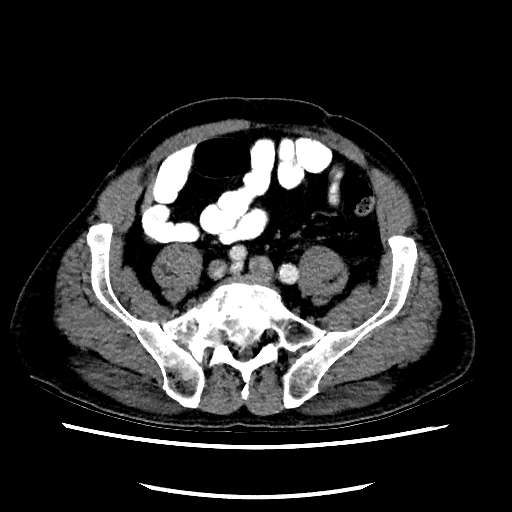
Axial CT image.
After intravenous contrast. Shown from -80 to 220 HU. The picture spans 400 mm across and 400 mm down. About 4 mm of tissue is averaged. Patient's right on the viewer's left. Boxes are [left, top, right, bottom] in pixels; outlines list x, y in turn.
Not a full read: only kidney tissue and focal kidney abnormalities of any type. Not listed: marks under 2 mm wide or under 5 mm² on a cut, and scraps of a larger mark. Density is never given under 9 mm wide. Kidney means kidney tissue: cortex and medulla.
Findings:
No kidney is on this slice, which lies roughly 8 cm below the level of the kidneys.